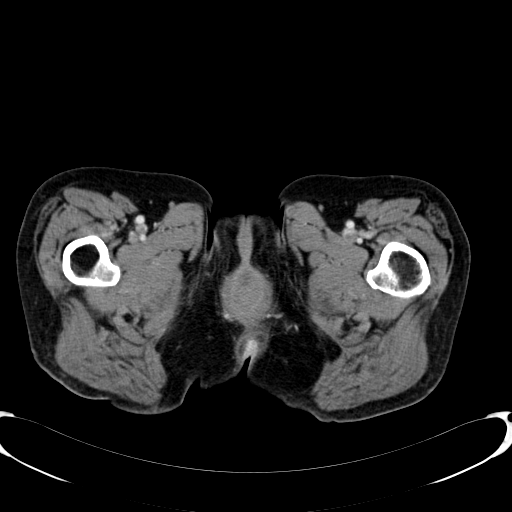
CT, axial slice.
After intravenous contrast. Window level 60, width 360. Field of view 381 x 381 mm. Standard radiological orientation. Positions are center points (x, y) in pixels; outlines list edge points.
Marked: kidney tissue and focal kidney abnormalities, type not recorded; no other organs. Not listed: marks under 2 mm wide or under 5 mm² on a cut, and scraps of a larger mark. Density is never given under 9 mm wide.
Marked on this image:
No kidney is on this slice, which lies about 20 cm below the level of the kidney.